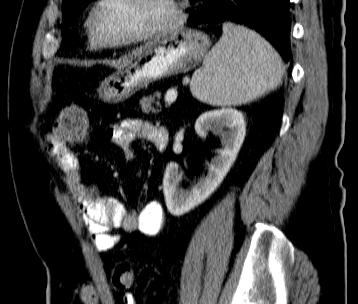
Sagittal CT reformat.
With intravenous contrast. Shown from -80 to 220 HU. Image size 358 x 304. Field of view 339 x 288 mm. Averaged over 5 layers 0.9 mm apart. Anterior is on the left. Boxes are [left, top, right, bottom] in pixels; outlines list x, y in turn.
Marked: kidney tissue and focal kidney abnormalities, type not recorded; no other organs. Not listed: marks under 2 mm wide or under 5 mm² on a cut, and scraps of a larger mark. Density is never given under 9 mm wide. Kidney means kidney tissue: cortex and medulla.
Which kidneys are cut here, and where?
Left kidney tissue: outline [217, 108, 234, 108, 239, 111, 242, 111, 246, 122, 246, 133, 244, 141, 233, 164, 216, 190, 208, 198, 184, 215, 174, 216, 170, 213, 167, 207, 163, 190, 163, 178, 165, 170, 170, 163, 177, 163, 177, 167, 182, 173, 181, 184, 185, 189, 189, 189, 192, 184, 194, 184, 205, 176, 208, 171, 210, 162, 217, 154, 217, 151, 222, 147, 222, 136, 213, 135, 210, 131, 207, 136, 203, 138, 198, 136, 195, 131, 195, 122, 201, 114, 203, 114, 206, 111, 210, 111].
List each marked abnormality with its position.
The left kidney shows no marked focal lesion here.